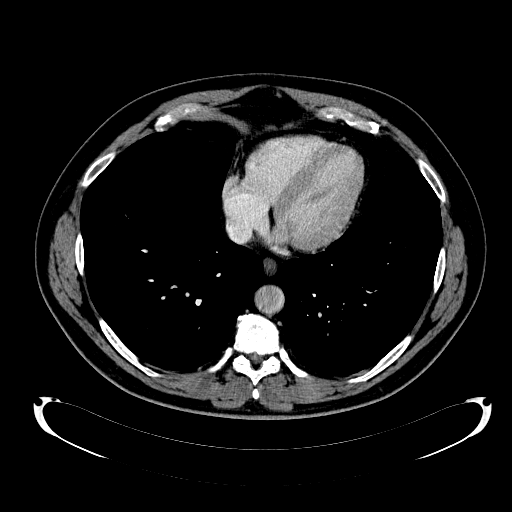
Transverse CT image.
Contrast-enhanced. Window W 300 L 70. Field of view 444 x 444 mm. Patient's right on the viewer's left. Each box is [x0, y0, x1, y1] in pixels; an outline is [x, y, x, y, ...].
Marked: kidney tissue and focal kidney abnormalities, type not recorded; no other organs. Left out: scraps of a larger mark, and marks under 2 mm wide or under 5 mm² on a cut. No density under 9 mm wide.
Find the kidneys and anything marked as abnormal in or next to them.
The slice lies above the level of the kidneys, by roughly 10 cm; no kidney tissue is cut.